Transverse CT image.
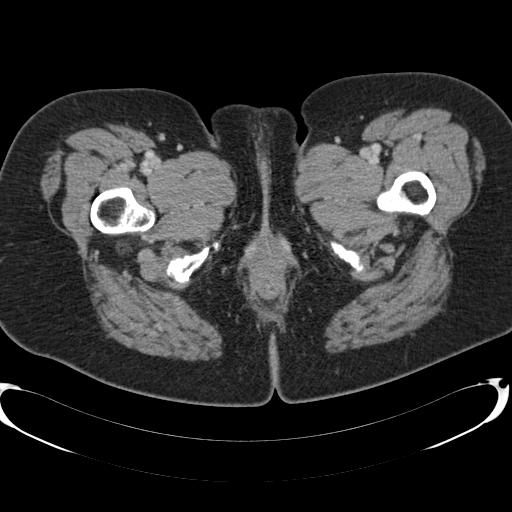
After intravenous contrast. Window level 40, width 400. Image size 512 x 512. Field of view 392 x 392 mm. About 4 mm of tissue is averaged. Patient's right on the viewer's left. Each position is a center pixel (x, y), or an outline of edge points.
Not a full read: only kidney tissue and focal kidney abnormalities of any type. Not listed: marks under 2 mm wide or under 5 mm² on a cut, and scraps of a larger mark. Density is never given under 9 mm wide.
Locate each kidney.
No kidney is on this slice, which lies roughly 22 cm below the level of the kidneys.
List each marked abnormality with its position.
None.